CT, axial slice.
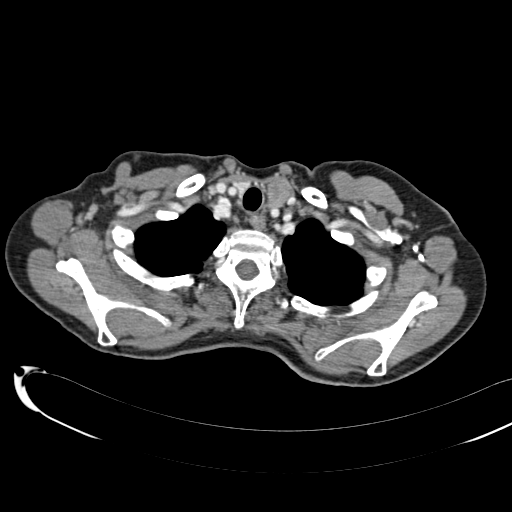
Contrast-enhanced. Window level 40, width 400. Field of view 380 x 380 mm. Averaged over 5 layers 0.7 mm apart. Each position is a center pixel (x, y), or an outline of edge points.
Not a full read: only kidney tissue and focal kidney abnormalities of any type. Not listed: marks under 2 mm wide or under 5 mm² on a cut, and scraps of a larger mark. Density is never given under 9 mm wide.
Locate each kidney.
The slice lies above the level of the kidneys, by roughly 22 cm; no kidney tissue is cut.
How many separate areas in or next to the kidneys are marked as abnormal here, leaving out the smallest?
None.